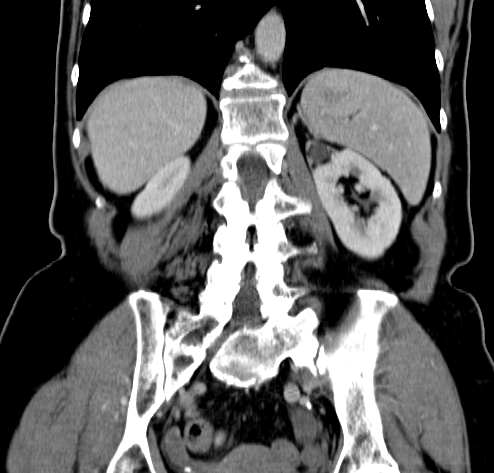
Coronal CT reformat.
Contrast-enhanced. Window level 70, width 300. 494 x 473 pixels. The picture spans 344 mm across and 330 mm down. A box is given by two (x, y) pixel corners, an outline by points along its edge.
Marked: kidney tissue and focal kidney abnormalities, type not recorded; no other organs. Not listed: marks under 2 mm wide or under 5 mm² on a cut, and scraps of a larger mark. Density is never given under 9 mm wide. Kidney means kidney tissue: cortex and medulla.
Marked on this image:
Right kidney tissue: (131, 153)-(192, 218). The left renal parenchyma is at (313, 148)-(404, 261).
No focal abnormality is marked in either kidney on this image.